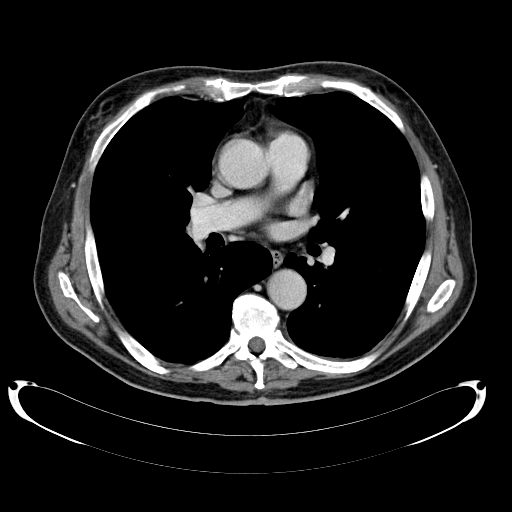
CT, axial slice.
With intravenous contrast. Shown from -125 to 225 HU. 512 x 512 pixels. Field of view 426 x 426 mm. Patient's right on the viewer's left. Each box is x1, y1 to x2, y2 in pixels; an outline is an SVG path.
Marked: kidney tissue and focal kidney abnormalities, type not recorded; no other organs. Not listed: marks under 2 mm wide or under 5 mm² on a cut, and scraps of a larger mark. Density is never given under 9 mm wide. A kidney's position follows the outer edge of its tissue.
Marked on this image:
This slice is roughly 12 cm above the level of the kidneys and shows no kidney.